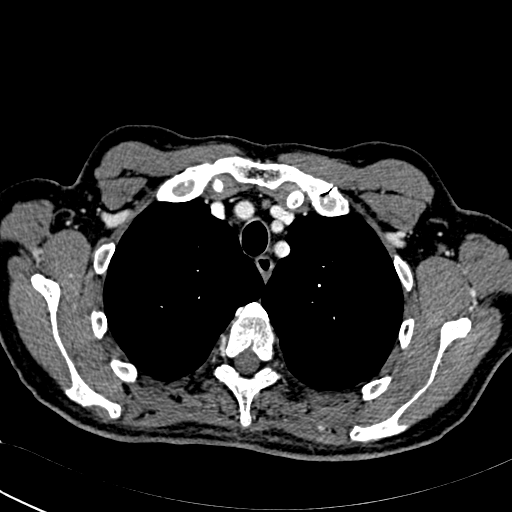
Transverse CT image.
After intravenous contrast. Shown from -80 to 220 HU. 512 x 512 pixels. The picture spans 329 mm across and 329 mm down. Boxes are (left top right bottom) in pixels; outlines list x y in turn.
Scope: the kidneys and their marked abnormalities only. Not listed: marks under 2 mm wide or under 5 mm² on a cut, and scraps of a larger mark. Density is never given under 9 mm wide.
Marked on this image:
The slice lies above the level of the kidney, by about 23 cm; no kidney tissue is cut.